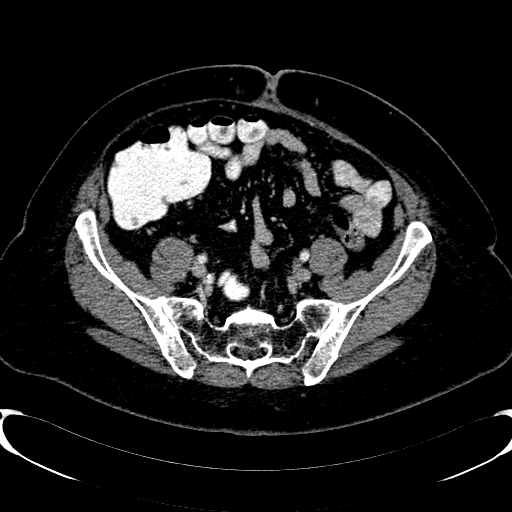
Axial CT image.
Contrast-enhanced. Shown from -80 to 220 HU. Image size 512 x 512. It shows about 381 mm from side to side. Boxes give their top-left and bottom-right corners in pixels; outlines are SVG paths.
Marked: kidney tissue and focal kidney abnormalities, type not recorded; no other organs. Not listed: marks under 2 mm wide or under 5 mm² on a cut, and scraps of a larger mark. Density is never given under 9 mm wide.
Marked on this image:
No kidney is on this slice, which lies about 7 cm below the level of the kidneys.